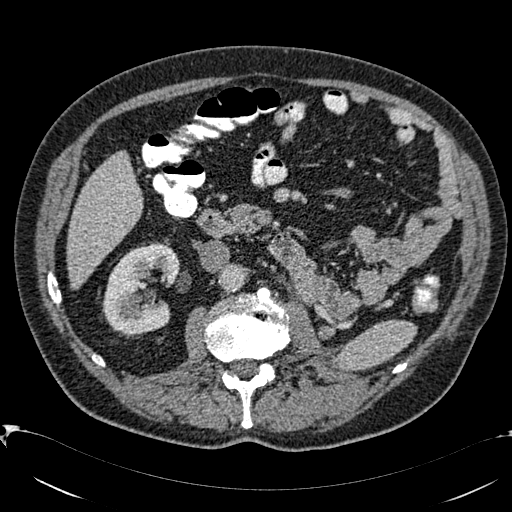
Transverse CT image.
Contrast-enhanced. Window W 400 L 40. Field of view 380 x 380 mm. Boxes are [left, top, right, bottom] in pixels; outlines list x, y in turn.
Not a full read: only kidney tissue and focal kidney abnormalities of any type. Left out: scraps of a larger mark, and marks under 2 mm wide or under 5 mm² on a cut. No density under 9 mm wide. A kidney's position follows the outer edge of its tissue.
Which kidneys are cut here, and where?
Right kidney tissue: outline [152, 244, 162, 244, 165, 247, 172, 249, 172, 251, 178, 257, 179, 274, 174, 283, 166, 284, 162, 282, 163, 273, 159, 269, 152, 269, 144, 278, 140, 280, 140, 281, 146, 285, 144, 288, 138, 288, 135, 294, 133, 295, 133, 298, 140, 299, 141, 306, 142, 306, 147, 300, 150, 300, 152, 298, 155, 298, 155, 301, 156, 303, 159, 300, 163, 300, 168, 307, 168, 322, 166, 325, 160, 327, 159, 329, 147, 331, 146, 333, 135, 335, 125, 334, 122, 331, 116, 330, 114, 327, 110, 325, 105, 315, 104, 302, 106, 290, 108, 289, 109, 278, 112, 274, 113, 269, 125, 255, 127, 255, 133, 249, 147, 247, 148, 245]. The left kidney is absent.
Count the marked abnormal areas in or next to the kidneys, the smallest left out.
None.
No focal abnormality is marked in the right kidney on this image.